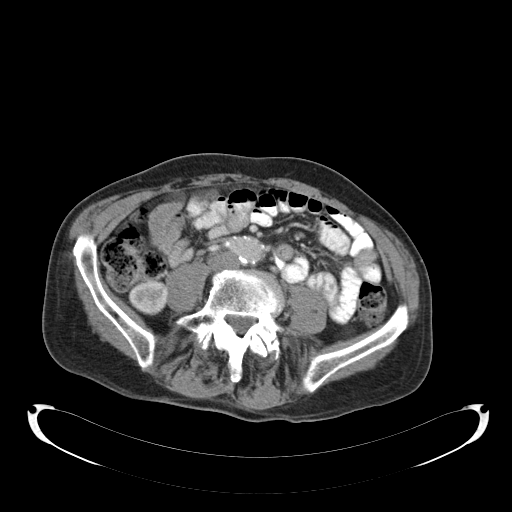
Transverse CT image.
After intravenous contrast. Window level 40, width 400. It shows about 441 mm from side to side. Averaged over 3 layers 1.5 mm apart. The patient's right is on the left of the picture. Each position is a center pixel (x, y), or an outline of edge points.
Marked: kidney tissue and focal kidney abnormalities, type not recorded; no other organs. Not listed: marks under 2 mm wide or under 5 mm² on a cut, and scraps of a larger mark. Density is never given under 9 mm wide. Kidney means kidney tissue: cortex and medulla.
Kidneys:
Right kidney tissue: outline (147, 280) (157, 280) (160, 282) (163, 282) (166, 284) (168, 288) (168, 298) (165, 308) (157, 313) (154, 313) (153, 315) (149, 315) (148, 313) (144, 313) (136, 309) (132, 305) (129, 296) (132, 290) (139, 284), cut through its lower pole. On the left, this cut meets only the lesion; it joins the kidney tissue on other slices.
- Right renal lesion, at center (140, 299); smaller than 5 mm in this plane.
- Lesion of the left kidney, at center (348, 332); only its edge is cut here.